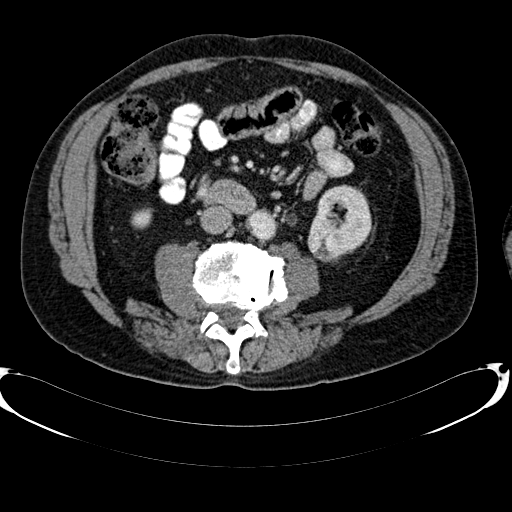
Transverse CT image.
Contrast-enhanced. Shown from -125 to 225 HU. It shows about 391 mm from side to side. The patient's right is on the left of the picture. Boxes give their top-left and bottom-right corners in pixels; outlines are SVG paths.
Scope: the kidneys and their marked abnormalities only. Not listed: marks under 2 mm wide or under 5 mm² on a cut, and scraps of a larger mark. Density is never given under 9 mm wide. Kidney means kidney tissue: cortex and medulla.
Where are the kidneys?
Right kidney tissue: outline M143 210L151 211L152 219L151 223L147 227L141 228L137 227L134 224V216L136 212Z; the slice crosses its lower pole. Left kidney tissue: outline M337 186H350L361 192L367 200L371 215V229L365 240L354 250L343 255H340V250L343 249V241L340 238V235L334 229L326 226H320L312 229L313 222L318 212V204L320 202L322 195L327 190Z; the slice crosses its lower pole.
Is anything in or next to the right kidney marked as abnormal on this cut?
No. No focal abnormality is marked in the right kidney on this image.
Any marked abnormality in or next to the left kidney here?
Yes. The left kidney has an abnormality of 30 by 26 mm, posteromedial part, at x1=307 y1=225 x2=344 y2=263; attenuation near 105 HU.